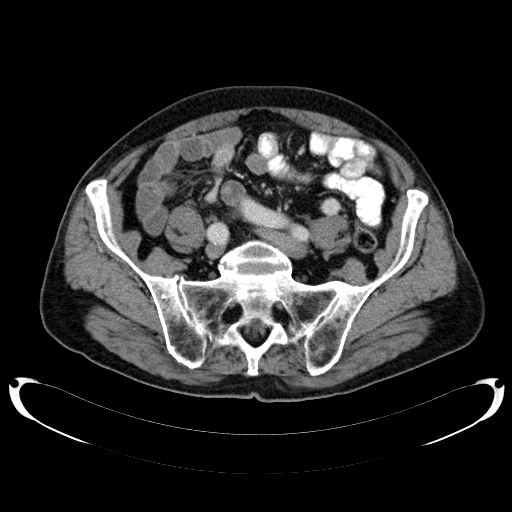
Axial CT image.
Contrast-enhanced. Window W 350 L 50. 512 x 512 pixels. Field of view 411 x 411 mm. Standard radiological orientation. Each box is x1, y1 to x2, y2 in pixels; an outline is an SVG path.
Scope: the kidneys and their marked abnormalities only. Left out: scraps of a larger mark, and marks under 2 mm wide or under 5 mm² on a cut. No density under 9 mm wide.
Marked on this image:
No kidney is on this slice, which lies about 6 cm below the level of the kidneys.